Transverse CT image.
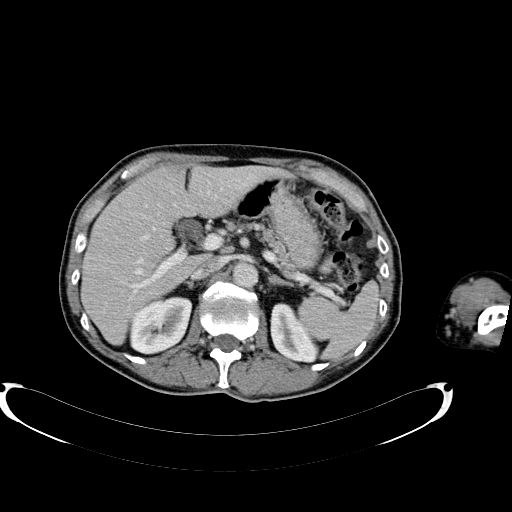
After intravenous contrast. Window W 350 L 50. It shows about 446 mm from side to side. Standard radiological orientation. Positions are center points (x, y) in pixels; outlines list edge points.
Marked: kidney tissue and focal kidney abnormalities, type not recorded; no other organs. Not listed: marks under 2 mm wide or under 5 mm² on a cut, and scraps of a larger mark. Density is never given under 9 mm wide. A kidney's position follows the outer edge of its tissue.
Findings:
Right kidney tissue: outline (170, 298) (184, 298) (189, 300) (192, 304) (189, 323) (183, 338) (180, 342) (172, 347) (160, 351) (156, 354) (142, 354) (141, 352) (134, 350) (131, 347) (131, 323) (134, 315) (140, 309) (157, 300) (166, 301); the slice crosses its upper third. Left kidney tissue: outline (278, 304) (285, 304) (290, 307) (301, 319) (308, 334) (318, 349) (318, 354) (314, 362) (306, 363) (288, 359) (284, 357) (276, 349) (272, 340) (270, 327) (272, 311) (274, 307); the slice crosses its upper third.
No abnormality is recorded in either kidney on this cut.